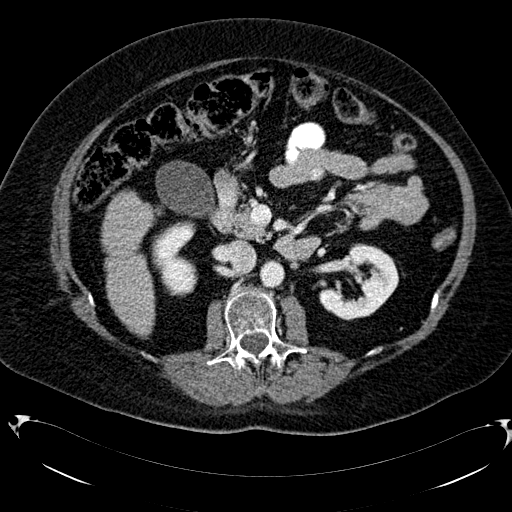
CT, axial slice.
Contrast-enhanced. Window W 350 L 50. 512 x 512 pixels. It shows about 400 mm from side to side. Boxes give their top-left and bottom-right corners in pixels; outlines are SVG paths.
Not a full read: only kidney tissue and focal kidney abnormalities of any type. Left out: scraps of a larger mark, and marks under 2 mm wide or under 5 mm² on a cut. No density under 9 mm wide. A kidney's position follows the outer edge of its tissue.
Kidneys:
Right kidney tissue: outline M180 223L189 224L192 227L194 234L188 242L176 252L175 255L178 259H182L195 269L196 283L191 291L173 293L166 287L164 283L163 274L161 273L156 257L154 255V245L157 239L174 225Z. Left kidney tissue: outline M356 244H366L367 246L378 248L379 250L387 253L393 260L394 264L396 265L398 273V284L388 300L378 310L373 312L369 316L357 317L356 319L347 320L342 319L341 317L333 314L331 311L326 310L323 304L321 303L320 294L326 289H332L333 291L339 292L345 301H357L360 299V297H363L365 295L364 292L362 291V283L368 280L372 274L376 272V270L375 267L369 264L368 262H367L366 264L357 265L351 260L350 257H348L349 250Z; the slice crosses its interpolar region.
No focal abnormality is marked in either kidney on this image.